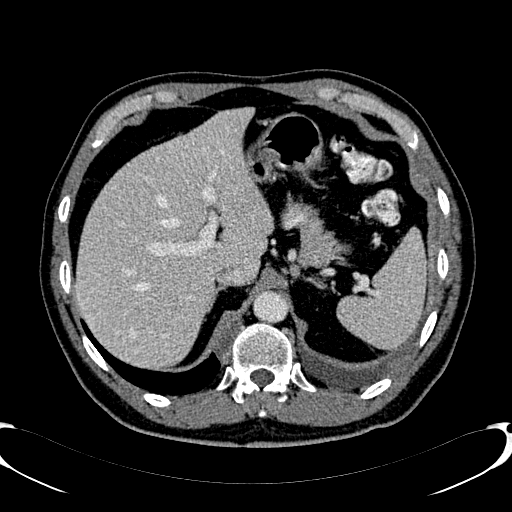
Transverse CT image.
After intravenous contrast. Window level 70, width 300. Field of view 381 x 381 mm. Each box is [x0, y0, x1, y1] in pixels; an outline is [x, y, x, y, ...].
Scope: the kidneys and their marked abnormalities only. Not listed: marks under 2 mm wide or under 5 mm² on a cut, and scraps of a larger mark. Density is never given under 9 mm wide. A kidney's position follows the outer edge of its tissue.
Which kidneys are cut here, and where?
This slice is roughly 3 cm above the level of the kidneys and shows no kidney.
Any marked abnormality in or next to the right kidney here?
No.
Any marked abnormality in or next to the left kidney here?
No.